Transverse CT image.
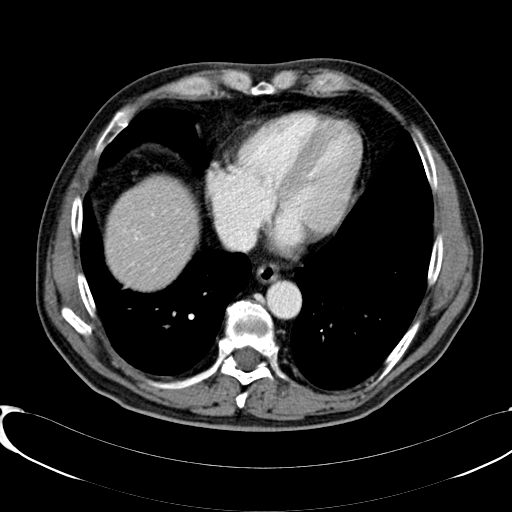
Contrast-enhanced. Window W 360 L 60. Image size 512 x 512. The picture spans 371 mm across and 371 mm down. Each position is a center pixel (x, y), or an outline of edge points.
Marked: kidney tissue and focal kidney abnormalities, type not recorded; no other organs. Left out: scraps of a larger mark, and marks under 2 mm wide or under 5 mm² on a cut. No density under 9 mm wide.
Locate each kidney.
No kidney is on this slice, which lies about 8 cm above the level of the kidneys.
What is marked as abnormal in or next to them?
None.